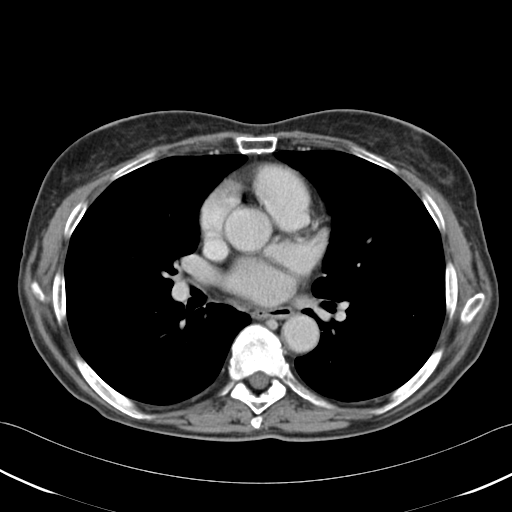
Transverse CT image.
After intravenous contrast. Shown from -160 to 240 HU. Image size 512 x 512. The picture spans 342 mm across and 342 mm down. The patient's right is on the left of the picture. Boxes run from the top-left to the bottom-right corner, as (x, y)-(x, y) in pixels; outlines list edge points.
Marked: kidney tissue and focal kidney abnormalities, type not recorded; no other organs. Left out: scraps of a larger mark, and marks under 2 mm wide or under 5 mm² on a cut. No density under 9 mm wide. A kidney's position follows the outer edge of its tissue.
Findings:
This slice is about 13 cm above the level of the kidneys and shows no kidney.